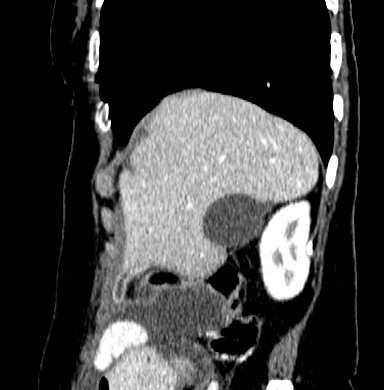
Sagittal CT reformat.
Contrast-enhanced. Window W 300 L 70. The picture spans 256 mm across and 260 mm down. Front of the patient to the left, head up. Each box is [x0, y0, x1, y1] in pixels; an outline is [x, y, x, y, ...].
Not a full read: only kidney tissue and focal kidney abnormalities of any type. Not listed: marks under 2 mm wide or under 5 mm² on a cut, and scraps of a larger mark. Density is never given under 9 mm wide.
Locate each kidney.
Right kidney tissue: [259, 198, 312, 302].
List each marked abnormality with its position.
The right kidney shows no marked abnormality here.